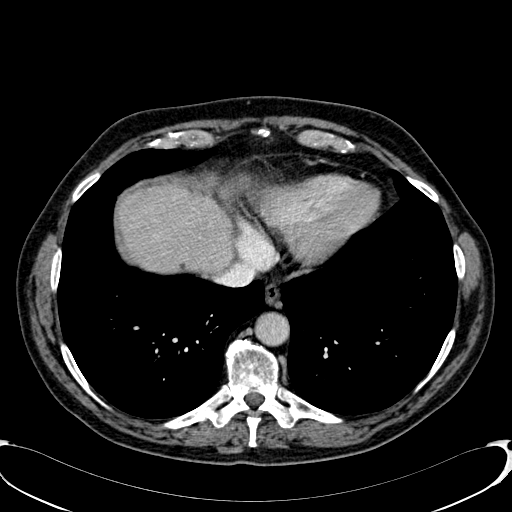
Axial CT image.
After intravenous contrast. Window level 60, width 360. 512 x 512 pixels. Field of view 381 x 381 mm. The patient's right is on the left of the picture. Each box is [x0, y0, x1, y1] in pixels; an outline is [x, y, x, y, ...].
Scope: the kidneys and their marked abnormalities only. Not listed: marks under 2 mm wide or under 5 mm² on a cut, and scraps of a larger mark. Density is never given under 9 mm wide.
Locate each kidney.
This slice is roughly 9 cm above the level of the kidneys and shows no kidney.
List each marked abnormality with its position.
None.